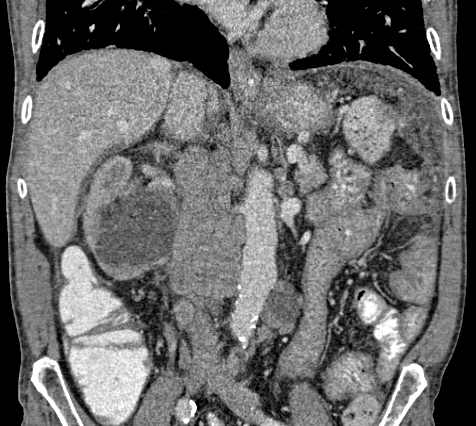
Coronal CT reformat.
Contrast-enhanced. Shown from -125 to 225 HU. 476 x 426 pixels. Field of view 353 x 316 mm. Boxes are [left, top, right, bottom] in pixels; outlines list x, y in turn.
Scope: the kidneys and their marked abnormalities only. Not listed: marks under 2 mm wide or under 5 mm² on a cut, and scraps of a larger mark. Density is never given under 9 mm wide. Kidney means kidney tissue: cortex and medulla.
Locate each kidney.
Right kidney tissue: in two parts, outline [115, 156, 127, 157, 132, 166, 132, 173, 125, 192, 116, 198, 103, 212, 102, 223, 104, 231, 99, 240, 97, 248, 99, 260, 91, 252, 84, 237, 84, 203, 90, 192, 95, 173, 105, 161] and outline [121, 259, 128, 259, 133, 264, 149, 264, 150, 267, 148, 270, 144, 271, 138, 277, 130, 278, 128, 280, 118, 280, 107, 274, 105, 270, 99, 264, 99, 261, 105, 264, 106, 264, 108, 262, 113, 262, 110, 263, 109, 265, 110, 266, 114, 266, 115, 263]. The left kidney is not seen on this cut.
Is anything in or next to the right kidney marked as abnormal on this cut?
No. The right kidney shows no marked focal lesion here.
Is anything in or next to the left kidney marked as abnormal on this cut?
No.